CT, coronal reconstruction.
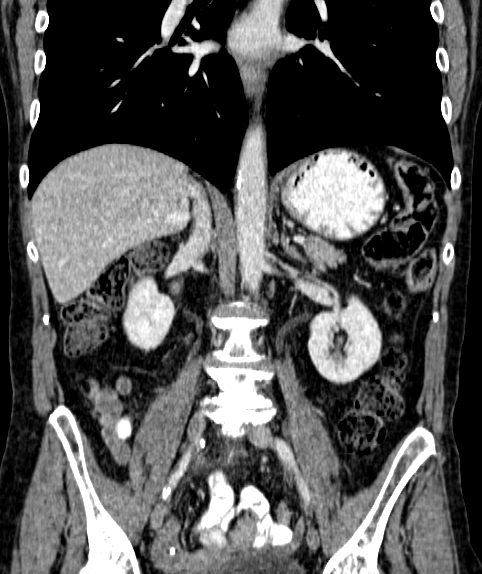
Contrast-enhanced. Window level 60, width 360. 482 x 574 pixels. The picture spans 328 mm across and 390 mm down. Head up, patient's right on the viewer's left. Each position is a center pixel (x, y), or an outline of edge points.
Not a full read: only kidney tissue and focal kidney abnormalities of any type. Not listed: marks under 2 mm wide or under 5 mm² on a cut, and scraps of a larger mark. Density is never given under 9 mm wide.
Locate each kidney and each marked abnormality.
Right kidney tissue: outline (139, 278) (151, 278) (154, 281) (158, 290) (161, 293) (166, 294) (168, 296) (174, 307) (175, 313) (170, 323) (169, 330) (158, 346) (154, 349) (142, 349) (131, 342) (125, 327) (123, 314) (129, 296) (133, 292) (133, 287). Left kidney tissue: outline (349, 300) (359, 300) (362, 302) (362, 305) (372, 314) (377, 322) (380, 335) (380, 353) (373, 366) (364, 371) (357, 379) (346, 384) (336, 384) (325, 379) (316, 368) (308, 351) (308, 340) (312, 330) (311, 323) (318, 314) (327, 313) (330, 311) (332, 313) (338, 313) (339, 312) (337, 309) (343, 309).
No focal abnormality is marked in either kidney on this image.